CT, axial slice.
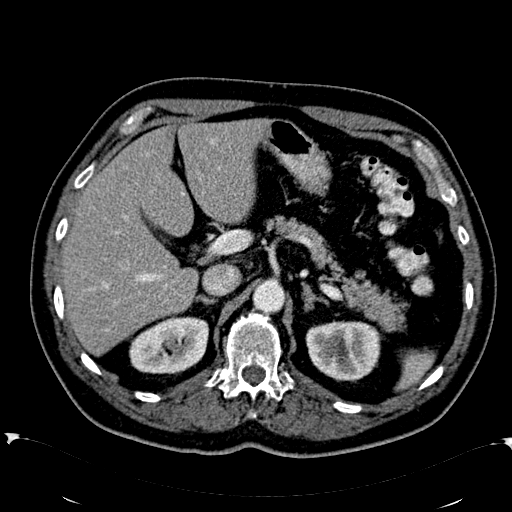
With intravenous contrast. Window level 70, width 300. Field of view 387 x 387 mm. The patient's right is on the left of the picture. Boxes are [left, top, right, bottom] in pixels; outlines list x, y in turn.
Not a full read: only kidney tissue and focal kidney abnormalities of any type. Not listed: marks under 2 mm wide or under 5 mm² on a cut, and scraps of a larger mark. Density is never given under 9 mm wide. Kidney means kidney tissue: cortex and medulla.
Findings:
Right kidney tissue: outline [181, 317, 198, 318, 204, 320, 208, 324, 209, 337, 203, 357, 196, 364, 179, 373, 151, 374, 134, 368, 131, 365, 130, 359, 132, 342, 141, 333, 152, 327, 164, 321], at the level of its upper pole. Left kidney tissue: outline [331, 323, 364, 323, 370, 325, 377, 332, 378, 342, 380, 343, 380, 355, 377, 358, 377, 363, 368, 374, 360, 378, 359, 380, 336, 380, 335, 378, 321, 372, 318, 369, 318, 367, 312, 363, 310, 353, 308, 352, 307, 347, 307, 333, 311, 328]; the slice crosses its upper pole.
No focal abnormality is marked in either kidney on this image.